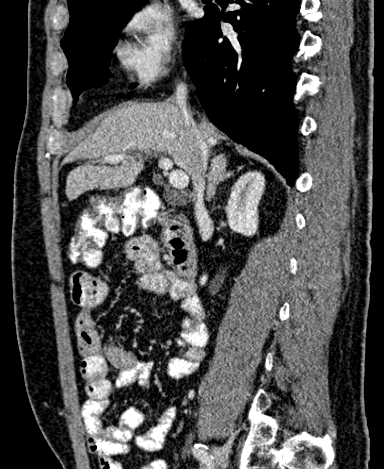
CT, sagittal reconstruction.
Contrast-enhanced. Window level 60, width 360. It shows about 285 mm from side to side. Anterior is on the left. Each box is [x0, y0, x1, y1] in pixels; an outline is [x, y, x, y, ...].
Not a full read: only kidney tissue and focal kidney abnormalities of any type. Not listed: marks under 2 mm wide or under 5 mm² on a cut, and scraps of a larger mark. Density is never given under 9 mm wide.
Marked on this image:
Right kidney [224, 170, 267, 238].
The right kidney shows no marked focal abnormality here.